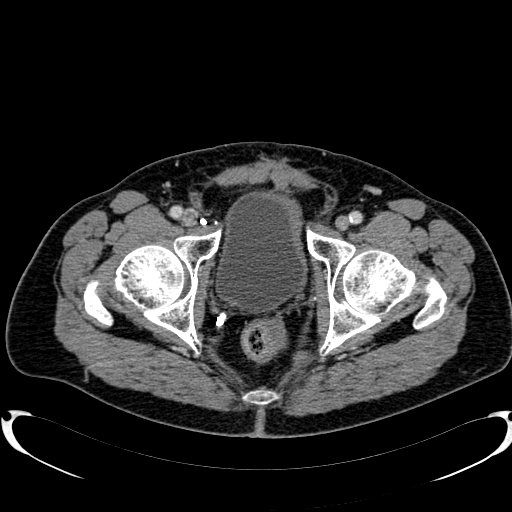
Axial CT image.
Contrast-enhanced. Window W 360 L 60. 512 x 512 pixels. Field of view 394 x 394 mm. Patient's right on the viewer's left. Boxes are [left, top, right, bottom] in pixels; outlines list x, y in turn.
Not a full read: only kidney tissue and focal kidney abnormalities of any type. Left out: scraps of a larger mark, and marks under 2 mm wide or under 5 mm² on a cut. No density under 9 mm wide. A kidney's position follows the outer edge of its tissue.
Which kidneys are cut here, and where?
This slice is about 18 cm below the level of the kidneys and shows no kidney.
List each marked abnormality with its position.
None.